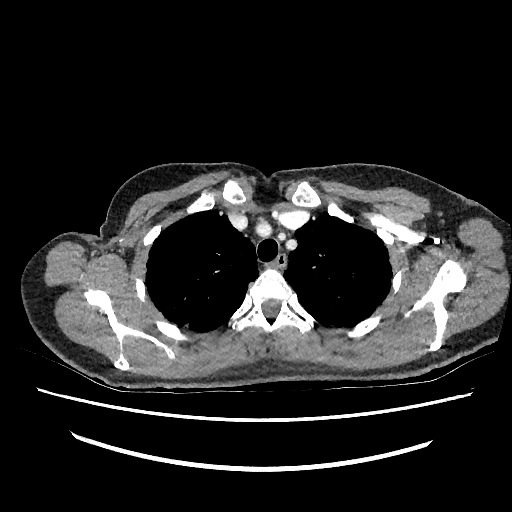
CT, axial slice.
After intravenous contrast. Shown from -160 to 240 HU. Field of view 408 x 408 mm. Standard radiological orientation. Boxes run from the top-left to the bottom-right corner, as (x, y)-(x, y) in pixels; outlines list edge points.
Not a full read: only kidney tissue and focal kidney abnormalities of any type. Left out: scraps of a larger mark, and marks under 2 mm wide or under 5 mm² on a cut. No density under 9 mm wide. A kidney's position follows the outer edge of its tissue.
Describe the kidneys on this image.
No kidney is on this slice, which lies roughly 22 cm above the level of the kidneys.